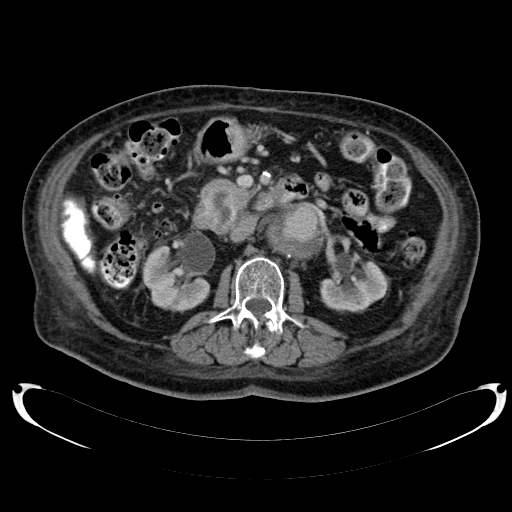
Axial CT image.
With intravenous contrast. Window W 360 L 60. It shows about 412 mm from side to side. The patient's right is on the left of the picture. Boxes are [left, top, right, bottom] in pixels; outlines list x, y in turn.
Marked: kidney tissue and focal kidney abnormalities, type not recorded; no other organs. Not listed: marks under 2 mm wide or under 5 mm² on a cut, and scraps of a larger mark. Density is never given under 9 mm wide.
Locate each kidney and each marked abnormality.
Right kidney tissue: outline [162, 247, 167, 247, 170, 251, 168, 263, 171, 271, 176, 276, 178, 283, 186, 284, 191, 280, 195, 279, 202, 280, 207, 284, 208, 294, 201, 304, 192, 309, 174, 310, 170, 308, 165, 308, 157, 304, 152, 299, 150, 295, 150, 289, 144, 281, 145, 265, 150, 255]; the slice crosses its interpolar region. Left kidney tissue: outline [369, 261, 374, 262, 380, 268, 380, 270, 384, 273, 385, 279, 387, 279, 388, 288, 383, 298, 371, 304, 364, 311, 359, 312, 338, 311, 337, 309, 328, 307, 323, 302, 321, 296, 321, 283, 323, 280, 333, 280, 344, 287, 351, 287, 355, 284, 357, 280, 361, 280, 364, 277, 362, 266]; the slice crosses its interpolar region.
- Right renal focal lesion, at [171, 300, 179, 305]; only its edge is cut here.